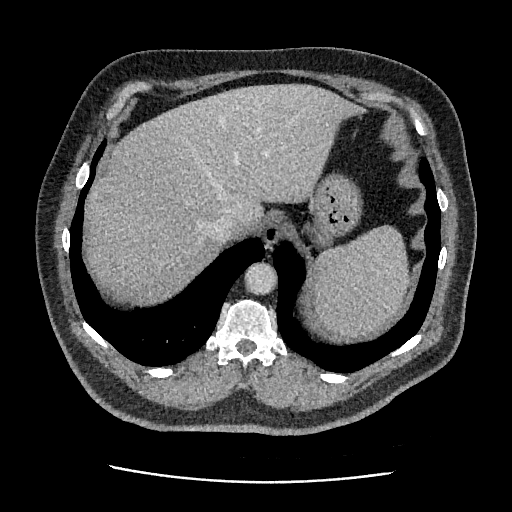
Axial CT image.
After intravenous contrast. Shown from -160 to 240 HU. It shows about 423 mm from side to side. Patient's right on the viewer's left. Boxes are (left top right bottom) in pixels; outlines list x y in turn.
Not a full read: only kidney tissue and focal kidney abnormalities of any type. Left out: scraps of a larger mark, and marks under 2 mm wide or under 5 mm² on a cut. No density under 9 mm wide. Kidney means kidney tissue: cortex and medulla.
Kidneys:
This slice is about 3 cm above the level of the kidneys and shows no kidney.